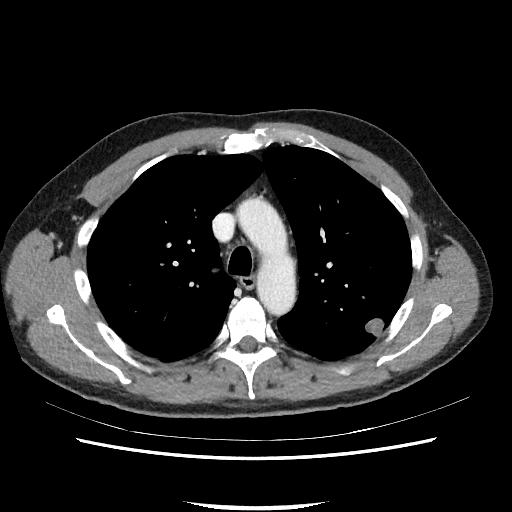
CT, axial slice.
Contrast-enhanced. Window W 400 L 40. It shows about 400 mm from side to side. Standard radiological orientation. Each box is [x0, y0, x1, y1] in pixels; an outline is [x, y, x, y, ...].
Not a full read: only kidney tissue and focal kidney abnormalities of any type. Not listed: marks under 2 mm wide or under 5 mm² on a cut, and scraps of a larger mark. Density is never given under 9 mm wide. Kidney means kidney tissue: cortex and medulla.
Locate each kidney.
This slice is roughly 19 cm above the level of the kidneys and shows no kidney.
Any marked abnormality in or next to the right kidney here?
No.
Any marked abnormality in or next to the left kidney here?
No.